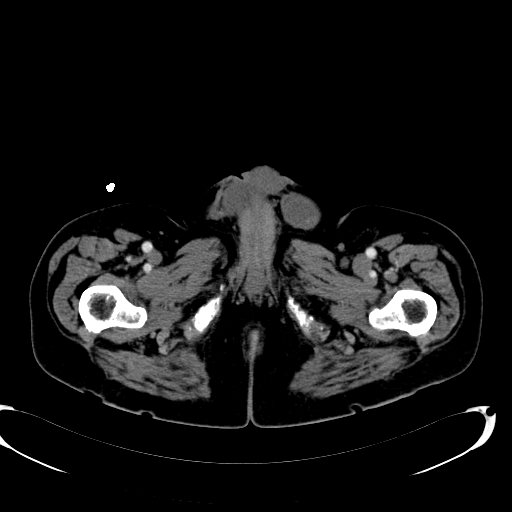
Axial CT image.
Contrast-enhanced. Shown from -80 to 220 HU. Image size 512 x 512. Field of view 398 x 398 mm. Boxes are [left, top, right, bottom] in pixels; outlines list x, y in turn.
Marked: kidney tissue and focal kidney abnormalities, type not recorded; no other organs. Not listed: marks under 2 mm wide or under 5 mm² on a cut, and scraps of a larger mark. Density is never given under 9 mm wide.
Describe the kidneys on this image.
This slice is roughly 26 cm below the level of the kidneys and shows no kidney.